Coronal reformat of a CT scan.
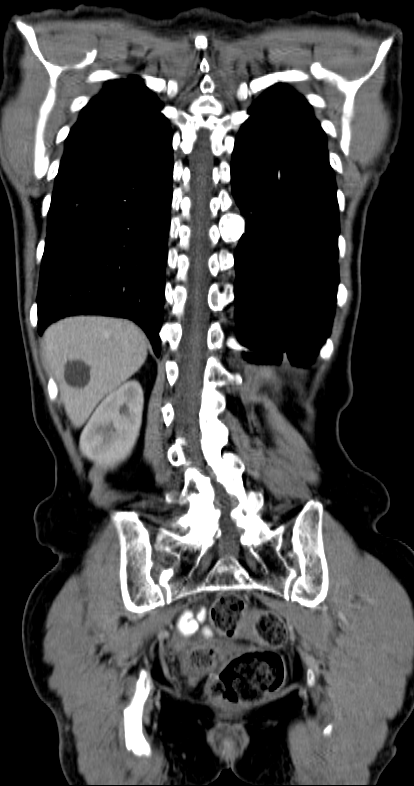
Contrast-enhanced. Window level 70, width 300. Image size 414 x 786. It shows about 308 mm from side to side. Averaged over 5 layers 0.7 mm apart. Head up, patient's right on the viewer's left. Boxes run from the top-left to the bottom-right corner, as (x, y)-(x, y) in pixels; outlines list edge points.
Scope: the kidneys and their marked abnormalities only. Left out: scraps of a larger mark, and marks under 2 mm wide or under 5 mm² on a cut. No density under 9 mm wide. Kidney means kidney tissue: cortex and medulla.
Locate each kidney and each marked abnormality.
The right renal parenchyma is at (77, 377)-(146, 472). The left kidney is not seen on this cut.
No focal lesion is recorded in the right kidney on this cut.